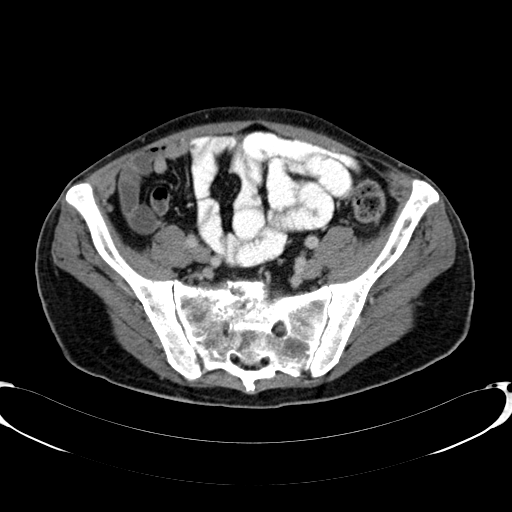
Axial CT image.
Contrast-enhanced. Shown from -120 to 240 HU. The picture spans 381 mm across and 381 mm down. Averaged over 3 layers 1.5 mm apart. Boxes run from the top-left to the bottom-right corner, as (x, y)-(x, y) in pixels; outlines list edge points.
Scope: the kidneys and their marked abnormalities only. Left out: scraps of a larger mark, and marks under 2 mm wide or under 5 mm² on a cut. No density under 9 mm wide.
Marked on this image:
This slice is roughly 10 cm below the level of the kidneys and shows no kidney.